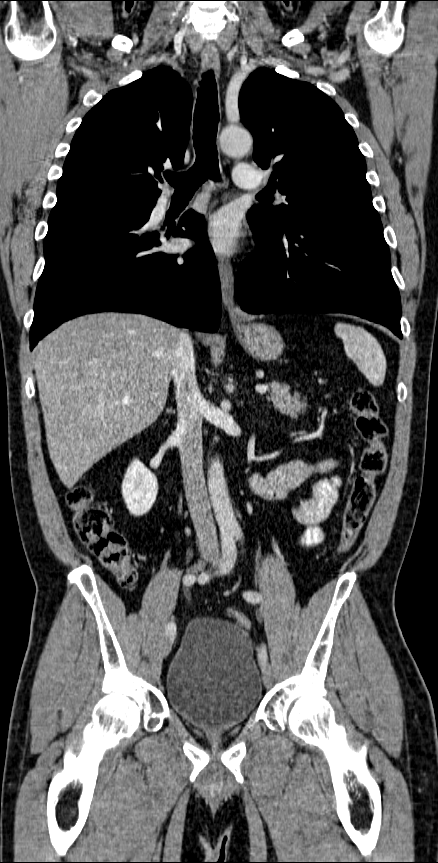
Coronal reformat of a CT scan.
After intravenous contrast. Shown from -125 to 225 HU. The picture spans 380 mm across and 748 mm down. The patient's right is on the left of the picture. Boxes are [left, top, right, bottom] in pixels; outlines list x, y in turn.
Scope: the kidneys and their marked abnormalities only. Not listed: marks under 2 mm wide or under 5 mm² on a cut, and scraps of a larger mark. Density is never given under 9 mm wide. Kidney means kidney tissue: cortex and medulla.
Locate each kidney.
Right kidney tissue: [119, 456, 160, 517]. No left kidney on this image.
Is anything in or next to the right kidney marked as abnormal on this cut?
No. No focal lesion is recorded in the right kidney on this cut.
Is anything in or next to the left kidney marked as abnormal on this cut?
No.